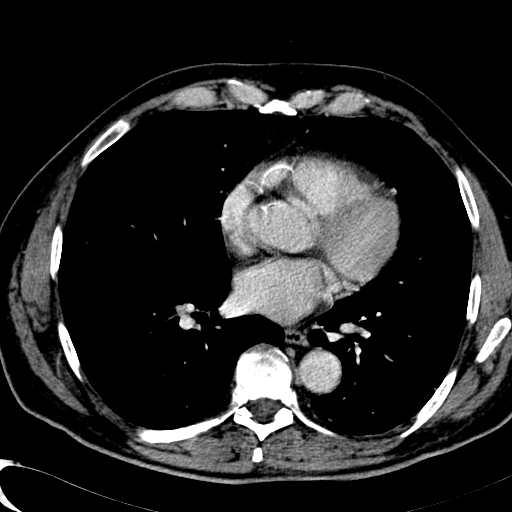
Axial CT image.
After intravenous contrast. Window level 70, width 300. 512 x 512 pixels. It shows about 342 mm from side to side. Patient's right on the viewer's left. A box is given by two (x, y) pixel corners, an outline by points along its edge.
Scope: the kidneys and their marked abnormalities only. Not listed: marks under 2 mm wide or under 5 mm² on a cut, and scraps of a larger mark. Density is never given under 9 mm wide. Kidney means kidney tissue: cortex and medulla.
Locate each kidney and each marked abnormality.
No kidney is on this slice, which lies roughly 11 cm above the level of the kidneys.